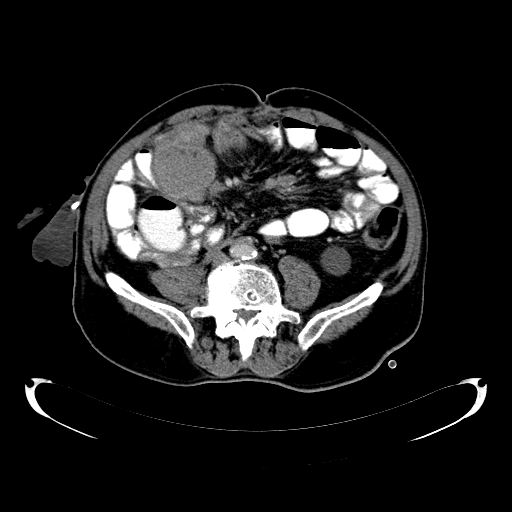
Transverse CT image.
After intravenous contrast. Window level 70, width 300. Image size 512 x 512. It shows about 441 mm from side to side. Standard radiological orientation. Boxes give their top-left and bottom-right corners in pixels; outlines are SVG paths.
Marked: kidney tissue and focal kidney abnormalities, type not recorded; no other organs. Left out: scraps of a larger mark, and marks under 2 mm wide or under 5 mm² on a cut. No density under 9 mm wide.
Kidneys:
No right kidney on this image. No left kidney tissue is outlined on this cut, only the focal abnormality.
[{"finding": "focal abnormality", "kidney": "left", "size": "27 x 25 mm", "density": "about 20 HU inside, near water density", "location": "x1=319 y1=245 x2=352 y2=277"}]